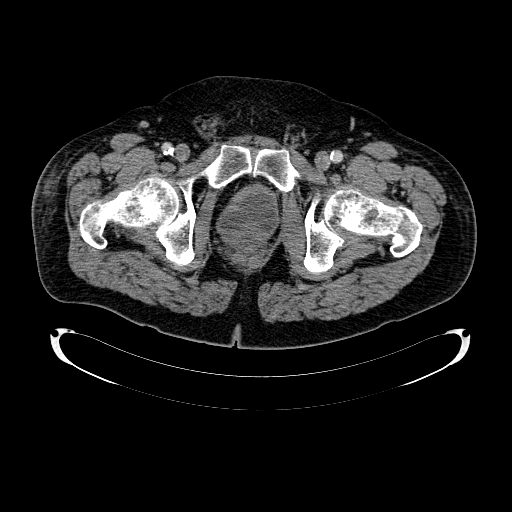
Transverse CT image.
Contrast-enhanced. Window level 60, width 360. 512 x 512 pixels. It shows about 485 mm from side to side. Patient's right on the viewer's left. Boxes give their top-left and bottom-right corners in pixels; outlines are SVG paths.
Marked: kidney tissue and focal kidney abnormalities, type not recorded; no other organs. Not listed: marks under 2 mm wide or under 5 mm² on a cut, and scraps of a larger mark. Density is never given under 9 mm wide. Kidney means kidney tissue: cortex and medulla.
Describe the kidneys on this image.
No kidney is on this slice, which lies roughly 17 cm below the level of the kidneys.